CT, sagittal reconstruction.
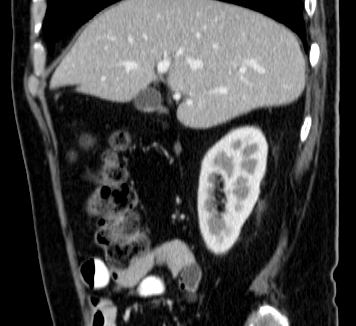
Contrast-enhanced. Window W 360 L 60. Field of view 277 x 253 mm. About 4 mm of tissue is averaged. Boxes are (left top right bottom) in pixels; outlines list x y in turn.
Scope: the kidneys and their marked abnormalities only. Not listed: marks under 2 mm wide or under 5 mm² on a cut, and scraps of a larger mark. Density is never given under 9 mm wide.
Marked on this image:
Right kidney (195 124 270 257).
No focal abnormality is marked in the right kidney on this image.